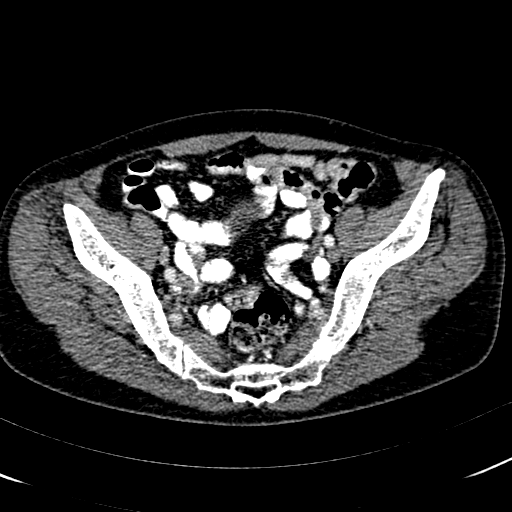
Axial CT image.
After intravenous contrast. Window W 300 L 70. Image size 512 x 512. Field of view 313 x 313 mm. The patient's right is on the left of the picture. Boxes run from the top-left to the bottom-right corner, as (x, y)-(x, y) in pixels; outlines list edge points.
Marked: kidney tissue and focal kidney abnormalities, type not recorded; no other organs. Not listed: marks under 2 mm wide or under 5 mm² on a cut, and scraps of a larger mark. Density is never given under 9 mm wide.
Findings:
This slice is roughly 12 cm below the level of the kidneys and shows no kidney.